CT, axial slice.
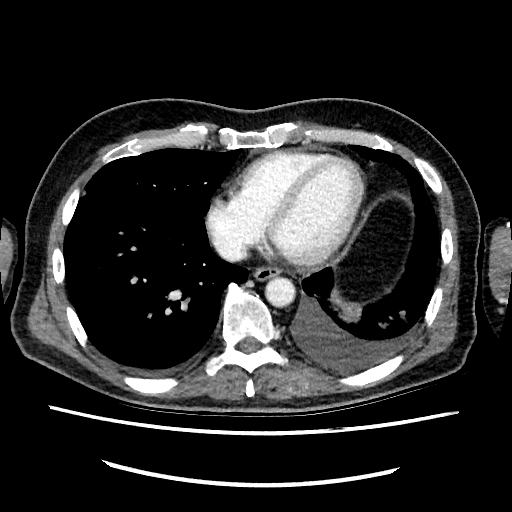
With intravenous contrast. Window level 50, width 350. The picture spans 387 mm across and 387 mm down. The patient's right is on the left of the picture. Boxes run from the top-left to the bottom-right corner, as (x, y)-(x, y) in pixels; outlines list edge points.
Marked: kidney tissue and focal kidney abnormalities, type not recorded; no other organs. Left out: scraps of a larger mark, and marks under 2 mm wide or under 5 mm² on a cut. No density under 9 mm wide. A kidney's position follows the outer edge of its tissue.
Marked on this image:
No kidney is on this slice, which lies about 9 cm above the level of the kidney.